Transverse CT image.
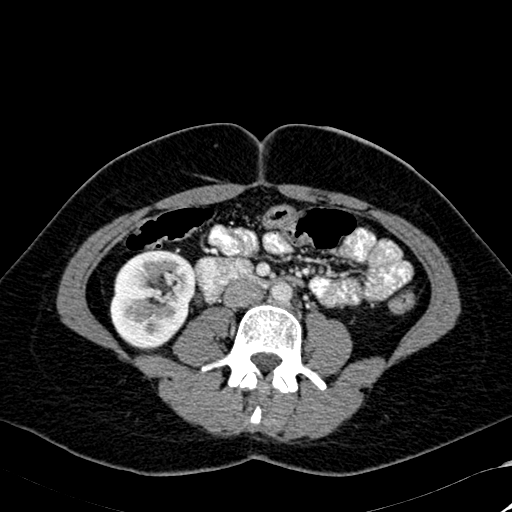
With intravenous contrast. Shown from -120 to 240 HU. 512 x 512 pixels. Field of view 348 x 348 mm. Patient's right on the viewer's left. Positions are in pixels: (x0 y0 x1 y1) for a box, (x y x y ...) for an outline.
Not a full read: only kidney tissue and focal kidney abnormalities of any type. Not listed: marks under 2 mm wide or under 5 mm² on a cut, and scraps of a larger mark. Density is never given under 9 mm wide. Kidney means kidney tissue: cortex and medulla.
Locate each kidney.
The right renal parenchyma is at (108 249 196 351). The left kidney ends at about this level.
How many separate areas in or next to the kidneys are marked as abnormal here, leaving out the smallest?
None.
The right kidney shows no marked lesion here.